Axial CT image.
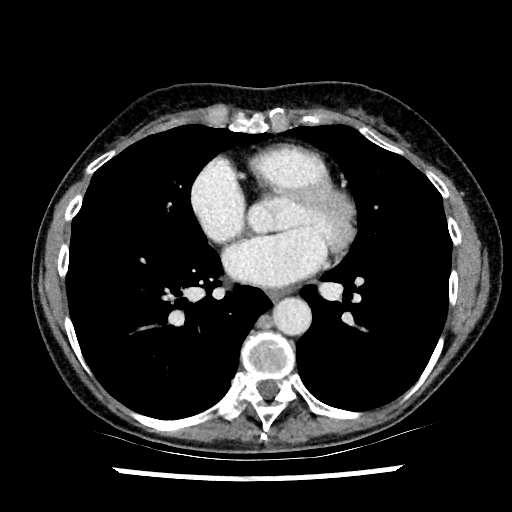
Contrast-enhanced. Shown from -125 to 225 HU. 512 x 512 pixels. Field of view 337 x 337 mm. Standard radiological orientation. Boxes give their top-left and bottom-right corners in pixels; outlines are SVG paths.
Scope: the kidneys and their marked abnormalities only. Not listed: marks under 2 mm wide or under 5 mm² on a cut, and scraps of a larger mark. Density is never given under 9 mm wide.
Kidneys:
This slice is roughly 10 cm above the level of the kidneys and shows no kidney.